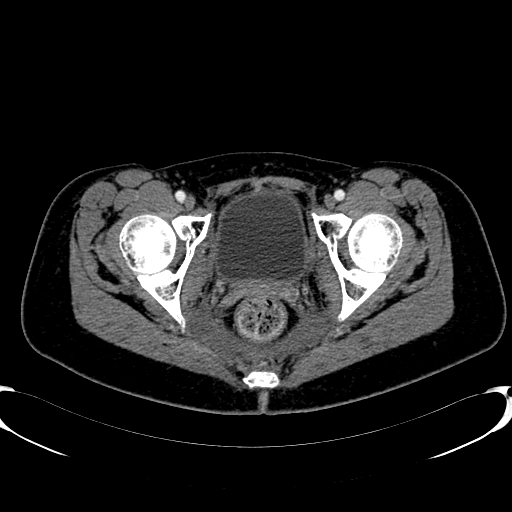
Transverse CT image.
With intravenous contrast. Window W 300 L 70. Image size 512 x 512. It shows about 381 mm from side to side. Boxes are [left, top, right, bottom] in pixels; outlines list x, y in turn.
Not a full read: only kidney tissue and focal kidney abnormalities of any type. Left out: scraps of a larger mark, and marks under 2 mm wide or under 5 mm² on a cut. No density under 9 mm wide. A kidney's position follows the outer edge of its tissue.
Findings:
This slice is roughly 15 cm below the level of the kidneys and shows no kidney.